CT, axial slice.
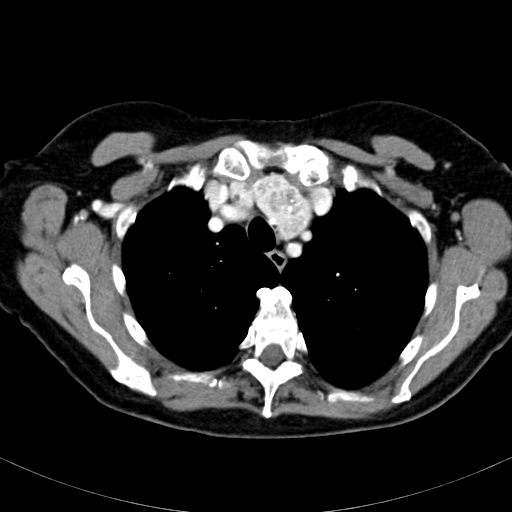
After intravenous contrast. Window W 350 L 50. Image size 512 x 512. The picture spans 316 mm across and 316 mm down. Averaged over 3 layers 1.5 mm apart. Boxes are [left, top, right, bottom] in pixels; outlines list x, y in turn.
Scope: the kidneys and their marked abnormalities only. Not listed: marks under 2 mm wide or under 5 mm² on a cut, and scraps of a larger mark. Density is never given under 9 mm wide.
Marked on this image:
The slice lies above the level of the kidneys, by about 15 cm; no kidney tissue is cut.